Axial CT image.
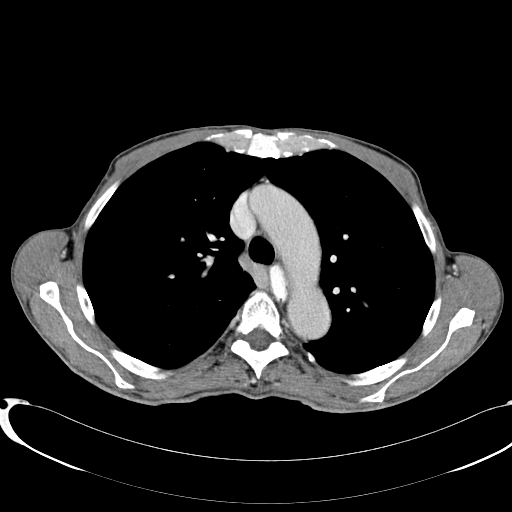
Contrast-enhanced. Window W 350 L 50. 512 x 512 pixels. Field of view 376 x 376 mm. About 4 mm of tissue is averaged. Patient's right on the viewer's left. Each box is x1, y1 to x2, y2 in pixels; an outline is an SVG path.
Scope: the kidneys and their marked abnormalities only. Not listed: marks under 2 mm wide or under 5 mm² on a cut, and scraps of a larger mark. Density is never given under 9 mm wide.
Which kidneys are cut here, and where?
No kidney is on this slice, which lies about 18 cm above the level of the kidneys.
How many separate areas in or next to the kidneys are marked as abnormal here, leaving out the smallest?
None.